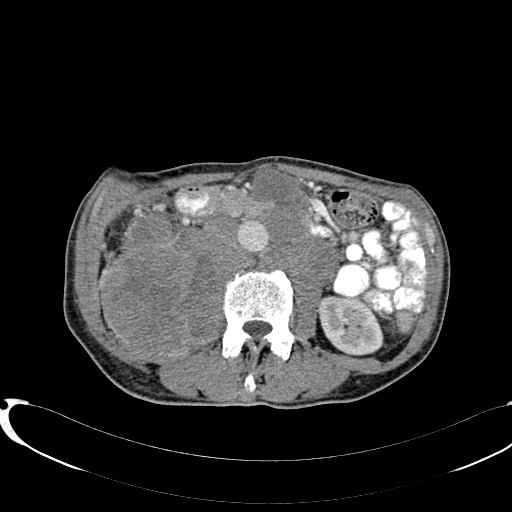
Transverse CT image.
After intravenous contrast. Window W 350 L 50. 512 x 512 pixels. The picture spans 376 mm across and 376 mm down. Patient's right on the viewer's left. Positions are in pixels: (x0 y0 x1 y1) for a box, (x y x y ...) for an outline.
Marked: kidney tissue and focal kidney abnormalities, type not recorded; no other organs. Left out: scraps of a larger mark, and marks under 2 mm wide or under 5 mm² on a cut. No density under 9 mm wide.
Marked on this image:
The right kidney is not seen on this cut. Left kidney tissue: (317 293 386 357), cut through its lower pole.
No focal abnormality is marked in the left kidney on this image.